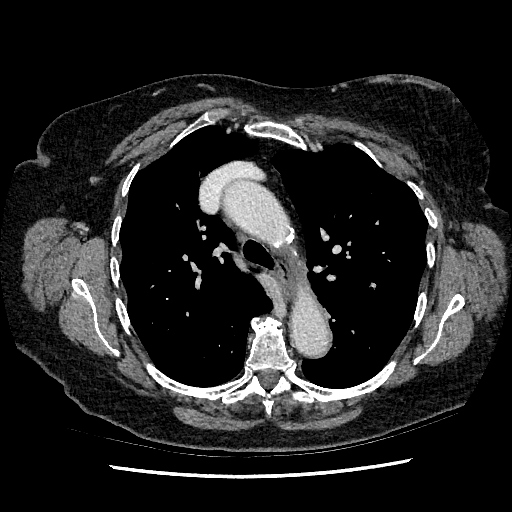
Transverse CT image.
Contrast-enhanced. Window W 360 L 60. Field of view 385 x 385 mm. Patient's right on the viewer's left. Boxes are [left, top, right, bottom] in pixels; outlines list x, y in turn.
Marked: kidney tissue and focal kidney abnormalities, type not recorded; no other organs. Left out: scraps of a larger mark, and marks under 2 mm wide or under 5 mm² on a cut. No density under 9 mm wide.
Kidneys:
The slice lies above the level of the kidneys, by about 12 cm; no kidney tissue is cut.